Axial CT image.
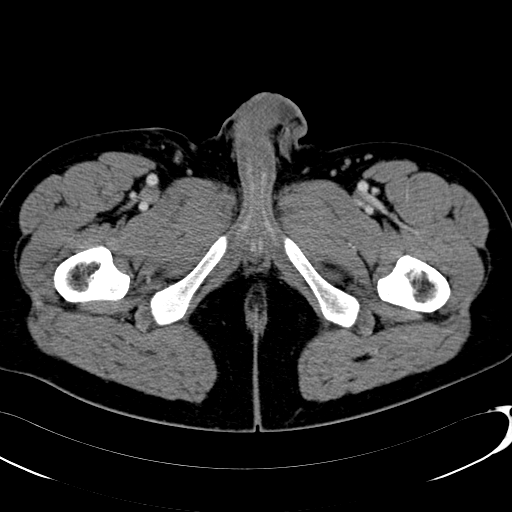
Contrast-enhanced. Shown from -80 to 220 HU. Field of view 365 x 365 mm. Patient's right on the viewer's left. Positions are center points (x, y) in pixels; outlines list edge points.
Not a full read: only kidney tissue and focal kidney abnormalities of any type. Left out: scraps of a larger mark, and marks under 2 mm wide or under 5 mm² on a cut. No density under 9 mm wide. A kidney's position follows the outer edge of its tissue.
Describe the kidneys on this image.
This slice is about 26 cm below the level of the kidneys and shows no kidney.